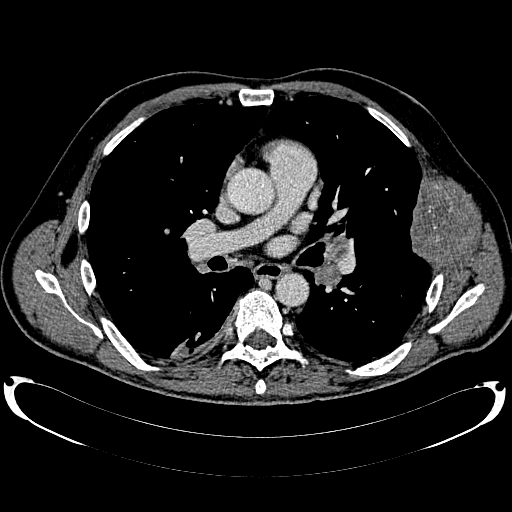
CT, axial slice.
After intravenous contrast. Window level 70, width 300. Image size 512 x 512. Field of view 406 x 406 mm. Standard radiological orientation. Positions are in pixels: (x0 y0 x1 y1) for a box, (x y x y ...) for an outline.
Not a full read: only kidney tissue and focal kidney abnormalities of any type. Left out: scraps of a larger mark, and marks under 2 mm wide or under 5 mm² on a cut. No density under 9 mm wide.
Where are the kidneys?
The slice lies above the level of the kidneys, by about 15 cm; no kidney tissue is cut.
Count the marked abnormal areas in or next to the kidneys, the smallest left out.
None.